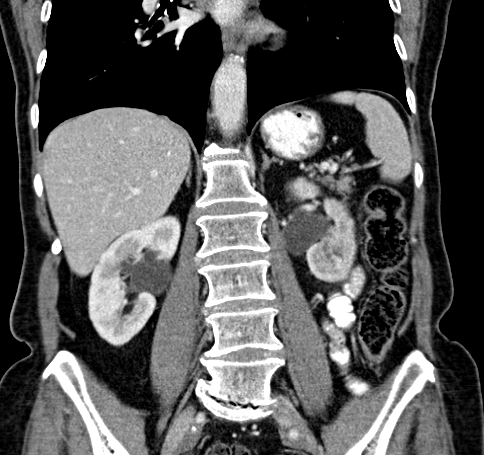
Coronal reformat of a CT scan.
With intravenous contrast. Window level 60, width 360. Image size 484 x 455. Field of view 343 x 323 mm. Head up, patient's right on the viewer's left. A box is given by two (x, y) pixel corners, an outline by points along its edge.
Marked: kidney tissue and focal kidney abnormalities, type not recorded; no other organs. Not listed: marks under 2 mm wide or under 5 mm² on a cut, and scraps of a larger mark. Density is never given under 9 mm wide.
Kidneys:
Right kidney tissue: (86, 214)-(183, 348). Left kidney tissue: in two parts, outline (299, 178) (304, 178) (317, 186) (319, 192) (316, 197) (313, 199) (302, 200) (301, 199) (295, 199) (291, 195) (289, 186) (295, 180) and outline (326, 198) (333, 198) (347, 207) (347, 210) (356, 227) (357, 242) (356, 258) (346, 279) (341, 282) (331, 284) (320, 281) (312, 274) (306, 256) (309, 246) (320, 240) (322, 232) (329, 231) (334, 226) (334, 222) (327, 216) (325, 211) (324, 203).
No focal abnormality is marked in either kidney on this image.